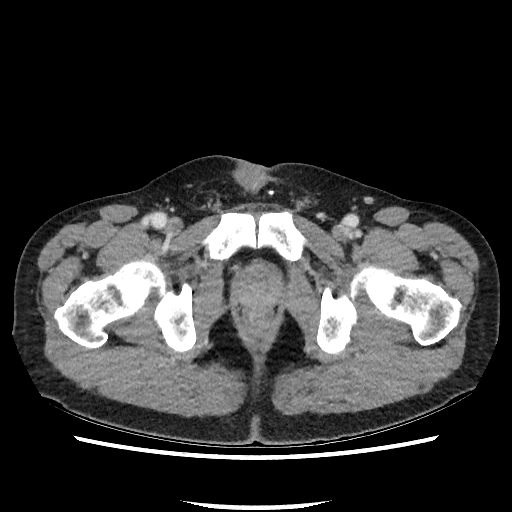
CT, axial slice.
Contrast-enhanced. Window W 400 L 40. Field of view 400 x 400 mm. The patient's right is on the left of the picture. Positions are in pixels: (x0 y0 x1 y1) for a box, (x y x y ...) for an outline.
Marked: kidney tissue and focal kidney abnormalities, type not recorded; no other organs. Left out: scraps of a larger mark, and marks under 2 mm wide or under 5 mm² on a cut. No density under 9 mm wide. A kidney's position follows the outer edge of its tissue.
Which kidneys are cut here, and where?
No kidney is on this slice, which lies about 21 cm below the level of the kidneys.
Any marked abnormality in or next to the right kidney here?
No.
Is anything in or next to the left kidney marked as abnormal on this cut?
No.